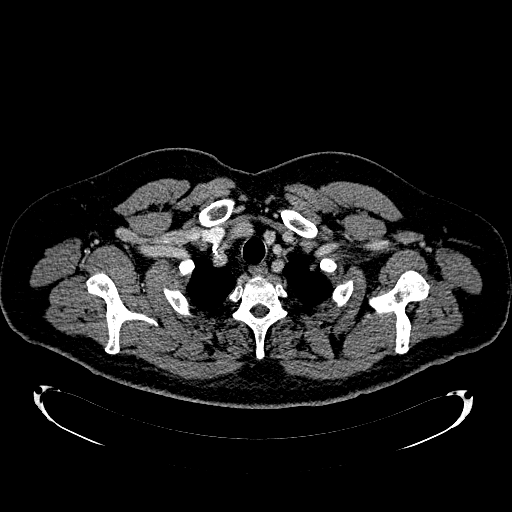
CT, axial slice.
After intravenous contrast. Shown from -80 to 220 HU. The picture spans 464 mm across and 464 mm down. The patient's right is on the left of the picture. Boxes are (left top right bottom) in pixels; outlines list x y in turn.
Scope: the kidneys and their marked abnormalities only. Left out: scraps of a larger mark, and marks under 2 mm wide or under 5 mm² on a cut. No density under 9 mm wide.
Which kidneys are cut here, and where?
The slice lies above the level of the kidneys, by roughly 27 cm; no kidney tissue is cut.
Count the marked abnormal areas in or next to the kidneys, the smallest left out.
None.